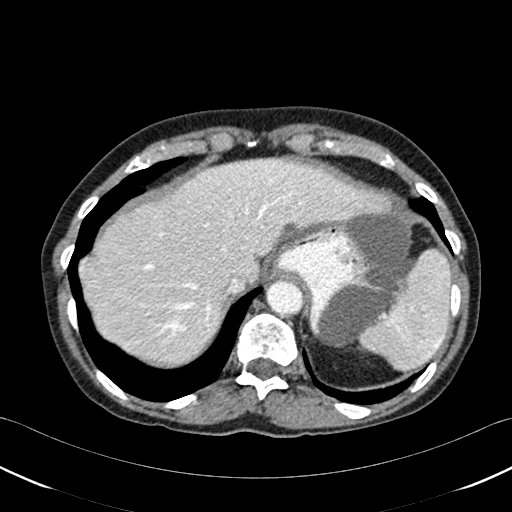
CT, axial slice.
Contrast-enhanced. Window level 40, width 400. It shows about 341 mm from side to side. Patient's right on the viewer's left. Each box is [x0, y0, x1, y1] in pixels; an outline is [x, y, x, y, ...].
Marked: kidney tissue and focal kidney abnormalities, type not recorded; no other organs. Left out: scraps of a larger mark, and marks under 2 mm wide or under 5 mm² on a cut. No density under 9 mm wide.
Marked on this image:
No kidney is on this slice, which lies less than 3 cm above the level of the kidneys.